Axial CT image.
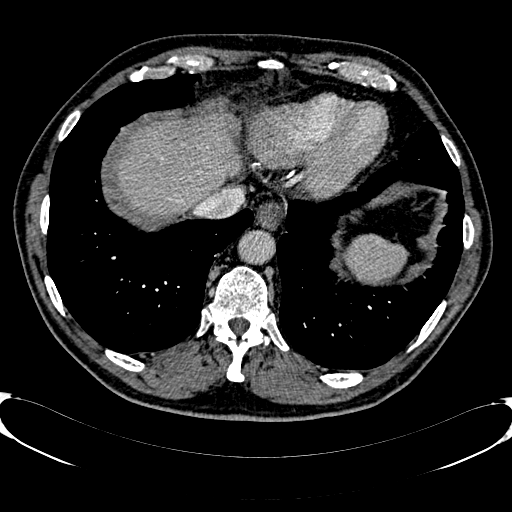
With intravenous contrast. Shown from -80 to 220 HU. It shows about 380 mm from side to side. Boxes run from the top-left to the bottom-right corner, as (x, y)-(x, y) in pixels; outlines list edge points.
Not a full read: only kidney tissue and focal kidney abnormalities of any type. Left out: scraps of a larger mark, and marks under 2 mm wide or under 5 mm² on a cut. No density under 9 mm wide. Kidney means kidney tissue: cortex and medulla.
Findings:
No kidney is on this slice, which lies about 5 cm above the level of the kidneys.